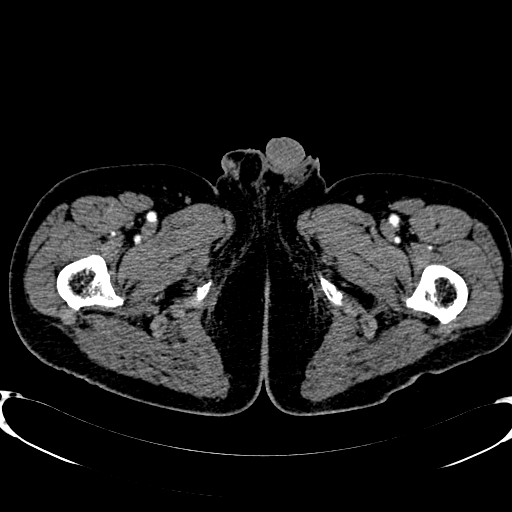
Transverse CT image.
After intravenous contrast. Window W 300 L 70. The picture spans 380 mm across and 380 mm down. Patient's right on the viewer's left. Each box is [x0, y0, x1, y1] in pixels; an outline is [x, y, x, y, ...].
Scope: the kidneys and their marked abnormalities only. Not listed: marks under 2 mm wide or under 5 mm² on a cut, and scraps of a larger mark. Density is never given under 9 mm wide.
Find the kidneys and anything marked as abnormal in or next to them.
This slice is about 27 cm below the level of the kidneys and shows no kidney.